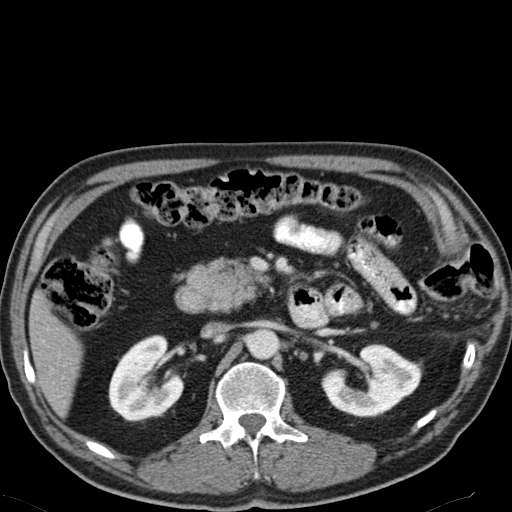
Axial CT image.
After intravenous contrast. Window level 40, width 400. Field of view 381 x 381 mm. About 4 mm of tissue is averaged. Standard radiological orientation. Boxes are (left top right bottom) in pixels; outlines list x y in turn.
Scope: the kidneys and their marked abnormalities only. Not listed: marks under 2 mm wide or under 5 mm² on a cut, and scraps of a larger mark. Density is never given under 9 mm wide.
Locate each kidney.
Right kidney tissue: outline (156 336 164 337 167 341 167 351 165 352 155 368 144 377 145 385 150 391 151 391 155 388 162 387 172 375 179 375 184 383 183 394 163 414 154 415 153 417 142 419 141 421 128 421 123 415 118 414 111 405 109 396 111 379 113 378 114 372 116 371 122 357 134 345 140 343 141 341); the slice crosses its middle third. Left kidney tissue: outline (368 345 383 345 384 347 392 349 400 356 402 356 404 359 415 364 421 371 421 379 419 380 418 387 415 389 413 394 405 396 399 403 397 403 392 409 387 411 386 413 375 415 374 417 359 417 358 415 345 413 344 411 337 409 335 406 333 406 331 401 325 394 323 379 328 372 333 370 341 370 344 371 344 382 346 386 352 388 353 390 364 392 369 390 370 380 374 377 374 373 372 372 370 365 361 359 360 356 361 349 367 347), at the level of its middle third.
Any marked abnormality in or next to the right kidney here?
No. No focal lesion is recorded in the right kidney on this cut.
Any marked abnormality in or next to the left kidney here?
No. No focal lesion is recorded in the left kidney on this cut.